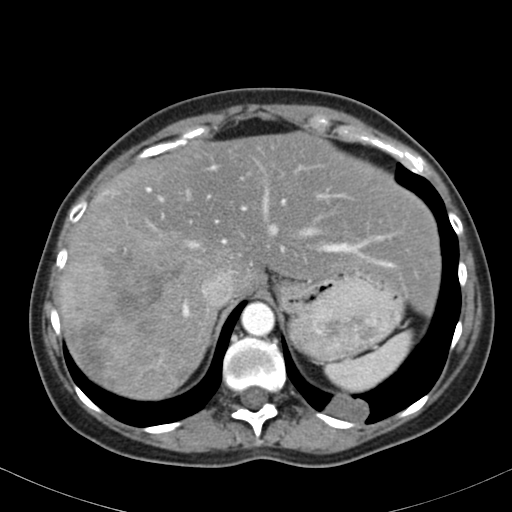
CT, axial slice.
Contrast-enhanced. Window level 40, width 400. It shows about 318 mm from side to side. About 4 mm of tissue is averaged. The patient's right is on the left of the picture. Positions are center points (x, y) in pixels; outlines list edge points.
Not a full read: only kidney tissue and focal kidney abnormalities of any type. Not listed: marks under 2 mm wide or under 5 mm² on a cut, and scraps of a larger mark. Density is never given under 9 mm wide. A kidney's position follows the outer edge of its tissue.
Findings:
No kidney is on this slice, which lies less than 3 cm above the level of the kidneys.